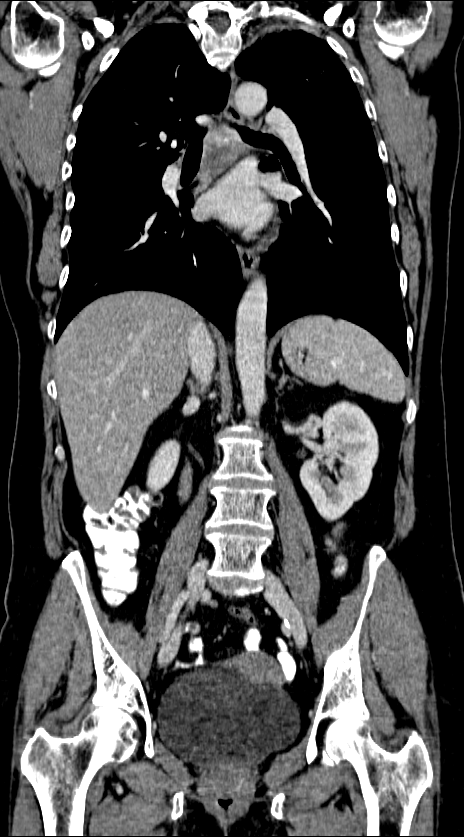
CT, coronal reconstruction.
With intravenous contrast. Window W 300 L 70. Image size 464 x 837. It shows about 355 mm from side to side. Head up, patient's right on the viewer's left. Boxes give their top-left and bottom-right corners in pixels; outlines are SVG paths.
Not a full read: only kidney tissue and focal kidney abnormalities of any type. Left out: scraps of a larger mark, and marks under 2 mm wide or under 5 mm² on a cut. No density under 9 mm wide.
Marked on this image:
Right kidney tissue: x1=146 y1=440 x2=181 y2=494. Left kidney tissue: x1=298 y1=400 x2=381 y2=523.
No focal lesion is recorded in either kidney on this cut.